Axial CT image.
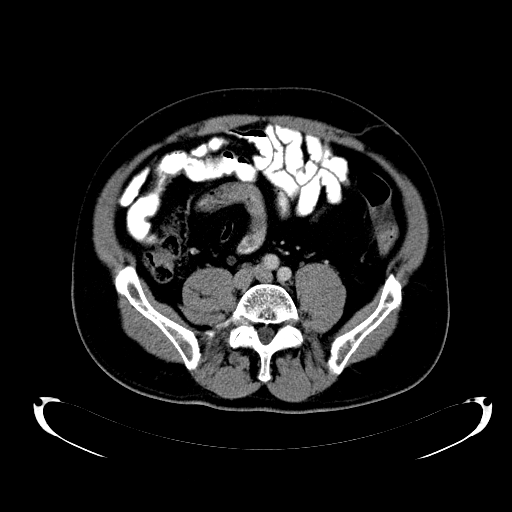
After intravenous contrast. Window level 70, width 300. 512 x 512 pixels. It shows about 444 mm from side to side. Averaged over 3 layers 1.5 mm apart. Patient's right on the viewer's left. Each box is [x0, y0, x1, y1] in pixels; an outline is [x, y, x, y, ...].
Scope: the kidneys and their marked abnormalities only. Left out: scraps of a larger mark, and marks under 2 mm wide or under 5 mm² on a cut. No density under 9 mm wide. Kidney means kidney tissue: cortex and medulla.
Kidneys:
The slice lies below the level of the kidneys, by roughly 4 cm; no kidney tissue is cut.